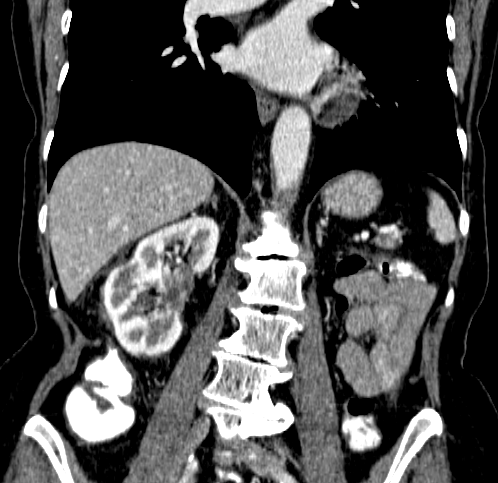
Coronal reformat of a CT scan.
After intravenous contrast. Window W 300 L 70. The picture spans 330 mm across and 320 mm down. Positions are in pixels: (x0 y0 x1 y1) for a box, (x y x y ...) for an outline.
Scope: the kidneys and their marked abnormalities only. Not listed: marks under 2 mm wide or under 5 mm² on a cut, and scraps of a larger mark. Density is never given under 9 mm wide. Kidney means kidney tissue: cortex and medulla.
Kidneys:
Right kidney tissue: outline (197 215 209 215 210 218 220 227 220 231 214 255 214 260 211 265 203 274 200 274 195 278 195 286 188 283 186 283 184 285 186 286 185 289 190 293 190 297 183 305 180 311 179 316 183 328 177 342 169 351 162 356 157 356 155 358 143 358 141 356 136 356 132 353 128 353 121 347 115 327 112 322 112 318 105 306 103 292 106 281 109 278 112 270 123 263 126 263 133 259 136 253 136 248 141 240 144 240 145 238 165 227 168 227 172 224 176 224 188 218 195 217). The left kidney is absent.
[{"finding": "abnormality", "kidney": "right", "site": "medial mid portion", "size": "7 x 5 mm", "location": "(183 282 194 293)"},
{"finding": "abnormality", "kidney": "right", "site": "medial mid portion", "size": "5 x 4 mm", "location": "(184 271 194 278)"}]